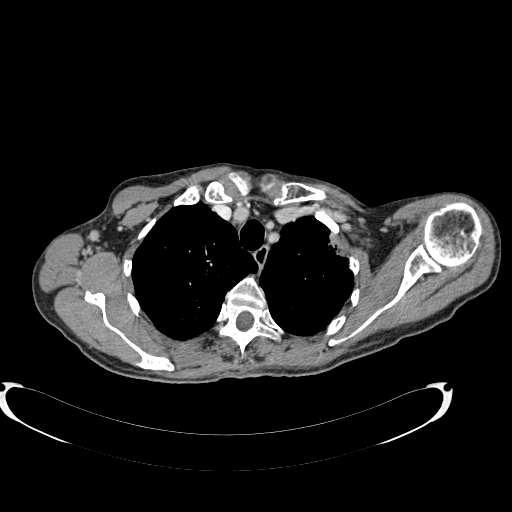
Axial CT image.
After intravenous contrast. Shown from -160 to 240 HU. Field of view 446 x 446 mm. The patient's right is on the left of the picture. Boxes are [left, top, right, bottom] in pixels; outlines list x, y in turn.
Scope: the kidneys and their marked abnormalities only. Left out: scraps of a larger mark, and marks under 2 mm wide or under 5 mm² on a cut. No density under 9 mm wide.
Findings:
The slice lies above the level of the kidneys, by about 25 cm; no kidney tissue is cut.